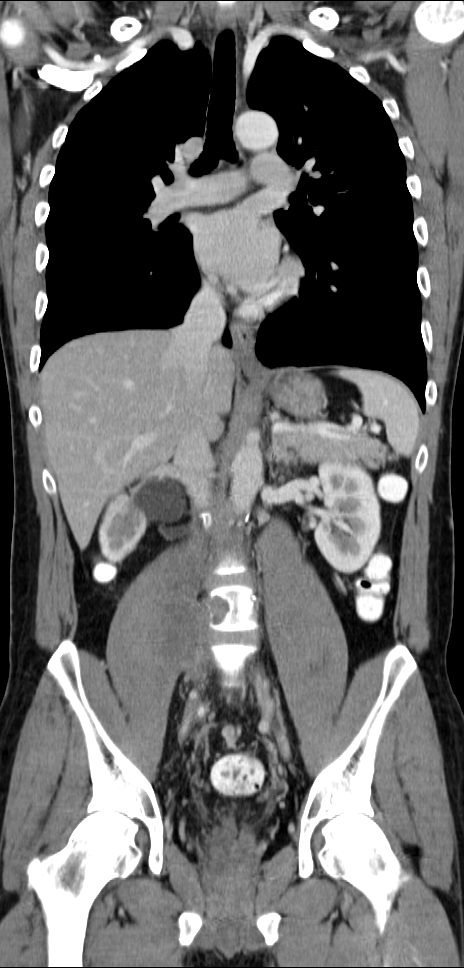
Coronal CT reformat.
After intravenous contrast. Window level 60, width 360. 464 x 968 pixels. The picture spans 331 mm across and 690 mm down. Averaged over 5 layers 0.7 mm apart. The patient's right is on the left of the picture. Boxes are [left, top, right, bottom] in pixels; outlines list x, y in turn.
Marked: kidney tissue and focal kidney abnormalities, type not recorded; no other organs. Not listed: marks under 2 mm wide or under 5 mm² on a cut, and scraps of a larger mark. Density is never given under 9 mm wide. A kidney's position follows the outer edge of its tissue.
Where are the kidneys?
Right kidney [97, 493, 149, 565]. The left renal parenchyma is at [313, 460, 383, 576].
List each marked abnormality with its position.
No focal abnormality is marked in either kidney on this image.